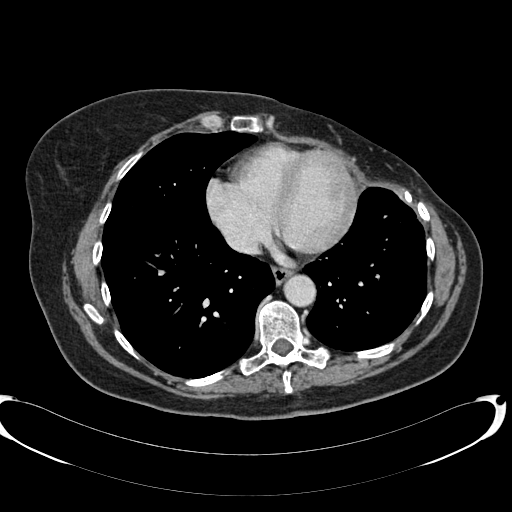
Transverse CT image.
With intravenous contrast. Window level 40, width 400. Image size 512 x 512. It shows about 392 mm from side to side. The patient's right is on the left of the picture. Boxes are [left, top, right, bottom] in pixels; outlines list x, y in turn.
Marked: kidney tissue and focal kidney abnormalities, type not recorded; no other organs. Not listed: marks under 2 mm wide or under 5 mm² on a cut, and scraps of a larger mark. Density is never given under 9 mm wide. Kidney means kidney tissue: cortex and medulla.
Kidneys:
The slice lies above the level of the kidneys, by about 8 cm; no kidney tissue is cut.